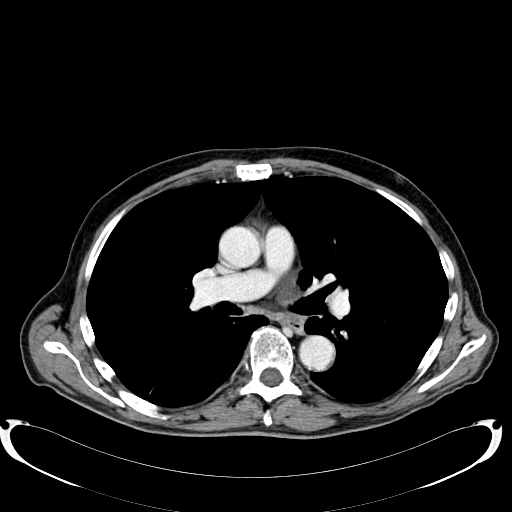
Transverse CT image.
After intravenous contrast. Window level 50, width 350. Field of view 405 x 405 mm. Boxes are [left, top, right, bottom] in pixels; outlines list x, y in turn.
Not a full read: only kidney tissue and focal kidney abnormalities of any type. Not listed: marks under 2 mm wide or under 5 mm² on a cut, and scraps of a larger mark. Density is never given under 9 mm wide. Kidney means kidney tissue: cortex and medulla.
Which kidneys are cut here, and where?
No kidney is on this slice, which lies about 16 cm above the level of the kidney.
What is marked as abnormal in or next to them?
None.